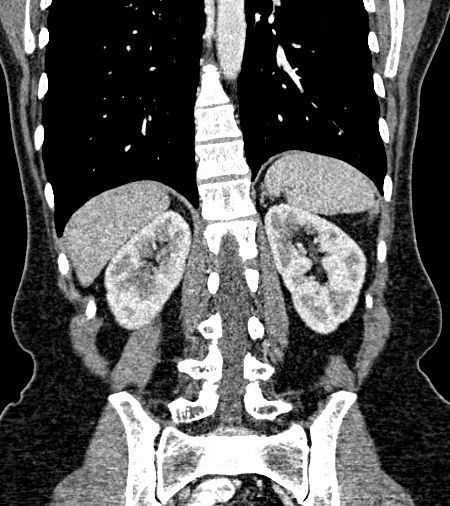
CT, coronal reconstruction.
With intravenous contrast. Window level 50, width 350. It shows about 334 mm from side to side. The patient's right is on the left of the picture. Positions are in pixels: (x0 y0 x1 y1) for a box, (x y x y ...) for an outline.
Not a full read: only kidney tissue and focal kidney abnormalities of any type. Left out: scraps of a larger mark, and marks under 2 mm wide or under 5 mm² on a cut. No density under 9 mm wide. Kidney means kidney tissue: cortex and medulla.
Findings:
Right kidney tissue: (103 209 193 329). The left renal parenchyma is at (263 203 368 333).
No focal abnormality is marked in either kidney on this image.